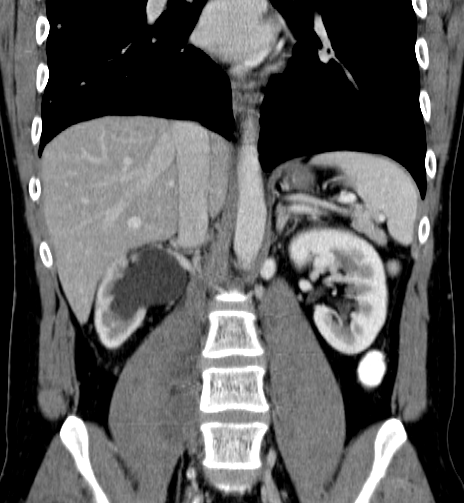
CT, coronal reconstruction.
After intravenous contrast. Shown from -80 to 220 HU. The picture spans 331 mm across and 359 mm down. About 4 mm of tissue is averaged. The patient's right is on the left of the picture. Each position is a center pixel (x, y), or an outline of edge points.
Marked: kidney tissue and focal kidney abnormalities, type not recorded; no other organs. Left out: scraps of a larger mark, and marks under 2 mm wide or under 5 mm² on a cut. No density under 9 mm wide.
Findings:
Right kidney tissue: outline (123, 253) (126, 259) (126, 267) (116, 290) (115, 303) (112, 305) (124, 317) (126, 317) (131, 314) (140, 305) (143, 305) (146, 308) (146, 315) (141, 326) (134, 334) (117, 351) (110, 351) (102, 343) (96, 330) (96, 297) (103, 277) (109, 268) (110, 264). Left kidney tissue: outline (327, 229) (343, 230) (359, 238) (362, 238) (378, 253) (381, 258) (382, 266) (385, 273) (388, 295) (385, 322) (370, 347) (356, 356) (346, 356) (336, 351) (327, 343) (323, 336) (320, 334) (316, 326) (316, 323) (313, 319) (313, 312) (317, 307) (328, 307) (337, 315) (342, 316) (348, 322) (350, 321) (351, 313) (355, 307) (355, 302) (353, 298) (350, 296) (350, 294) (347, 292) (348, 282) (343, 279) (337, 279) (319, 257) (311, 257) (304, 267) (298, 268) (293, 263) (290, 254) (290, 245) (292, 240) (298, 234) (305, 232) (307, 230).
No lesion is recorded in either kidney on this cut.